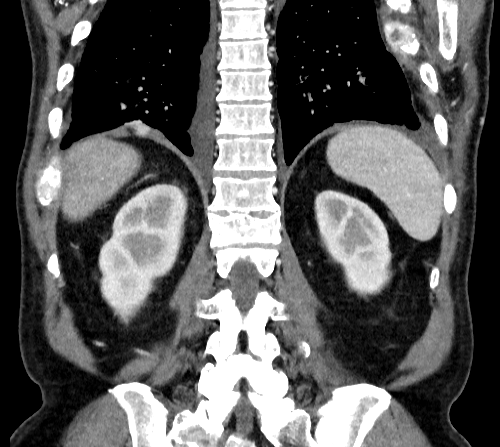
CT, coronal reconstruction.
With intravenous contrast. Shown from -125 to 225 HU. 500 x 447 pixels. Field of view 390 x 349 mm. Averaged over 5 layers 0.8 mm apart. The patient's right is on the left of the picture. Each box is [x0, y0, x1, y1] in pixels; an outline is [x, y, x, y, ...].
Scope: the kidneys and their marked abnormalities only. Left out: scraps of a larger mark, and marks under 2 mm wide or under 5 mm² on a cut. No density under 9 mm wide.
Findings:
Right kidney [98, 180, 189, 321]. Left kidney tissue: [313, 187, 394, 297].
No focal abnormality is marked in either kidney on this image.